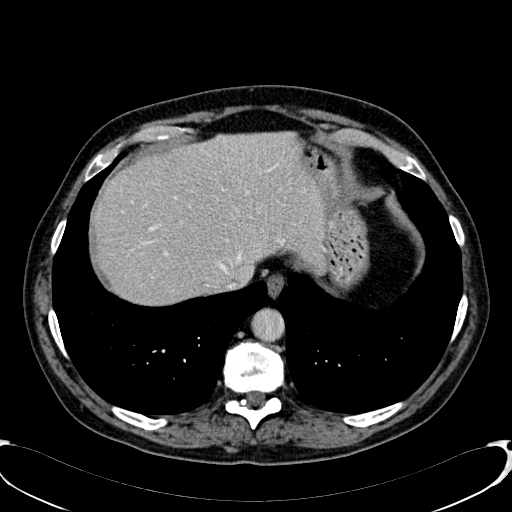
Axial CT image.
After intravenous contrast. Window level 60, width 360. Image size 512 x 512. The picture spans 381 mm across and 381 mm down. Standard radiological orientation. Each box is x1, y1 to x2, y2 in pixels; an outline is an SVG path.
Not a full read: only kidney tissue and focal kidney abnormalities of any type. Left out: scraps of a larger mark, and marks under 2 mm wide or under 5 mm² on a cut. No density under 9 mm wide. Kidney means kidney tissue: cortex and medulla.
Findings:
The slice lies above the level of the kidneys, by about 7 cm; no kidney tissue is cut.